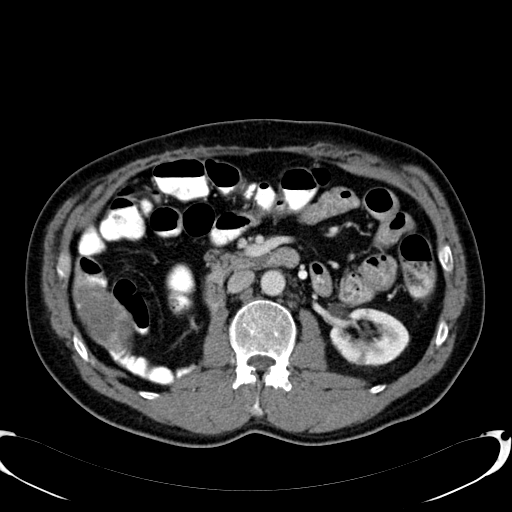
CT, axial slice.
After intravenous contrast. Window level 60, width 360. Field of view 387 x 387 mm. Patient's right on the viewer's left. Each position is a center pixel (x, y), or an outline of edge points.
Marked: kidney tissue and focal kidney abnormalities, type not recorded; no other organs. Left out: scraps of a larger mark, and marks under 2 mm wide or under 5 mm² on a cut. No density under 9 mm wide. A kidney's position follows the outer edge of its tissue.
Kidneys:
There is no right kidney. Left kidney tissue: outline (361, 308) (366, 309) (365, 311) (367, 313) (369, 312) (368, 309) (385, 312) (386, 314) (393, 316) (395, 319) (397, 319) (404, 325) (408, 331) (409, 341) (404, 351) (396, 359) (386, 364) (366, 365) (366, 355) (363, 353) (357, 360) (357, 363) (352, 363) (346, 357) (344, 357) (343, 354) (333, 344) (331, 339) (331, 331) (335, 325) (342, 326) (340, 327) (343, 328) (344, 331) (354, 340) (363, 340) (368, 343) (370, 341) (377, 340) (380, 338) (381, 334) (371, 321) (357, 320) (355, 322) (351, 320) (352, 312); the slice crosses its lower pole.
- 0.9 x 0.7 cm focal abnormality of the left kidney, posteromedial part, at center (362, 358).
- Focal abnormality of the left kidney, at center (367, 311); under 5 mm on this cut.